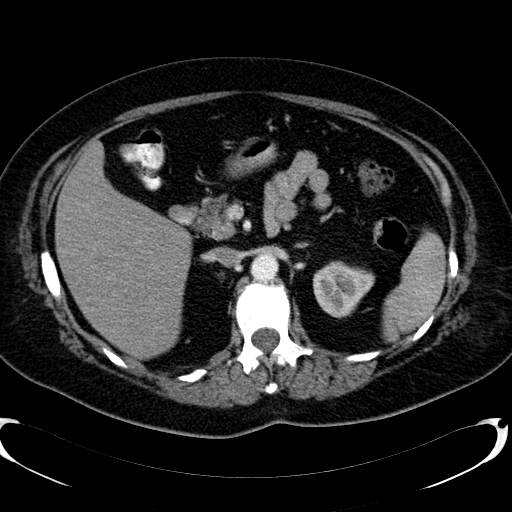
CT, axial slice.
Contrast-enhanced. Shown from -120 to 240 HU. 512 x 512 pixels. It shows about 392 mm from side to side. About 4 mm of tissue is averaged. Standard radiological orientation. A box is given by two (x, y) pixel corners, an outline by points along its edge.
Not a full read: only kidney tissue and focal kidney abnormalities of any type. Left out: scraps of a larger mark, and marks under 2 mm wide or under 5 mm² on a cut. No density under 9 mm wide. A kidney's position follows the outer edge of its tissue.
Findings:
No right kidney on this image. Left kidney tissue: (311, 260)-(377, 321), cut through its upper pole.
The left kidney shows no marked abnormality here.